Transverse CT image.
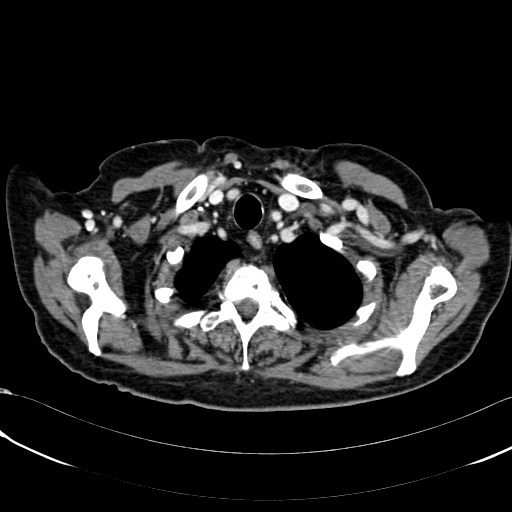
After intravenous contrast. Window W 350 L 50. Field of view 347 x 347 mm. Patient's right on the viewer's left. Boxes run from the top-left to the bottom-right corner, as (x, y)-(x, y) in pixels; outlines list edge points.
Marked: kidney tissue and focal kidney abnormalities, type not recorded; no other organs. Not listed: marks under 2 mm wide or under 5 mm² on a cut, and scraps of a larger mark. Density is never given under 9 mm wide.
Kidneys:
The slice lies above the level of the kidneys, by about 21 cm; no kidney tissue is cut.